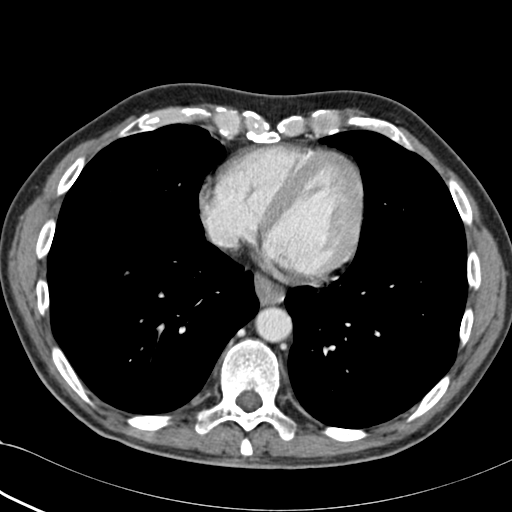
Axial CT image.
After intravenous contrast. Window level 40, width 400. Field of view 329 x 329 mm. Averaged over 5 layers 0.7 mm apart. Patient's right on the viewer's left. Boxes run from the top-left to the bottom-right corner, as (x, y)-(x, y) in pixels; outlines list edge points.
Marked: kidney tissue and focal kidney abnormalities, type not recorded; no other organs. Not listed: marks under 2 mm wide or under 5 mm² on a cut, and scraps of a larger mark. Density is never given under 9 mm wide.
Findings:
The slice lies above the level of the kidney, by about 8 cm; no kidney tissue is cut.